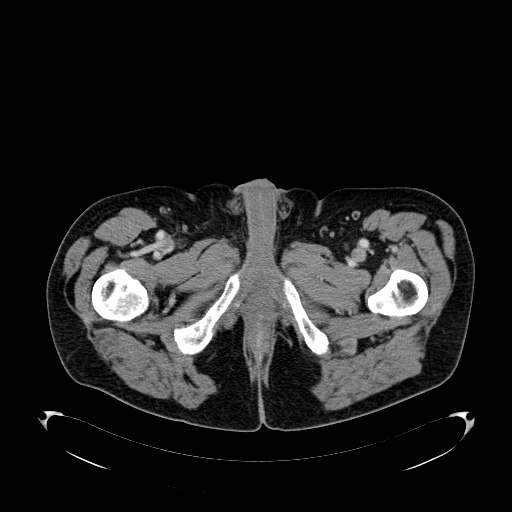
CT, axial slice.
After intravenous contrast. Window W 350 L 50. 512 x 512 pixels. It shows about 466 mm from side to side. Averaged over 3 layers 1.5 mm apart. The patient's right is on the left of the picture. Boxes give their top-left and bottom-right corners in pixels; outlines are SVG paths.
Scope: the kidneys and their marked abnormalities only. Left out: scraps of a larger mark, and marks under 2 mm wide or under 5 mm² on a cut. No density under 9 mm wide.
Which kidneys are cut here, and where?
No kidney is on this slice, which lies roughly 27 cm below the level of the kidneys.
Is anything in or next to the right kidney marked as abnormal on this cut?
No.
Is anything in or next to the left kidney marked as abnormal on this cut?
No.